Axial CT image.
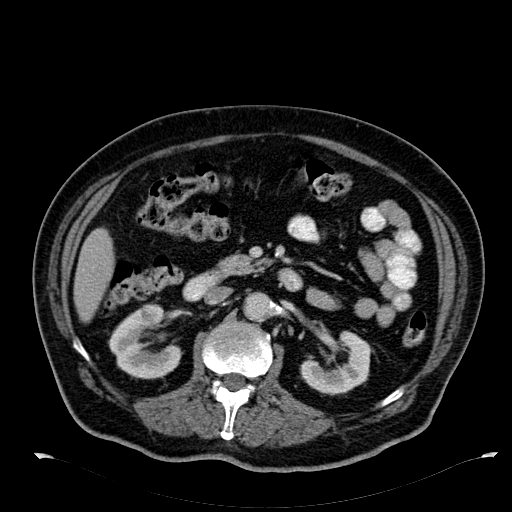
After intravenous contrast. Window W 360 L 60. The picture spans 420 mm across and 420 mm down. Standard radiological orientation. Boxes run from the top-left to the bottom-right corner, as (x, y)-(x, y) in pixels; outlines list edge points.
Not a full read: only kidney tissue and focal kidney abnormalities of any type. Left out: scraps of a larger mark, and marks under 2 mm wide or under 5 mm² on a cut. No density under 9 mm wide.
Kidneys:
Right kidney tissue: outline (145, 305) (160, 306) (163, 311) (163, 317) (160, 322) (156, 325) (153, 325) (152, 327) (147, 328) (141, 335) (139, 342) (144, 344) (143, 349) (154, 354) (155, 352) (160, 352) (164, 350) (168, 346) (176, 345) (182, 352) (182, 355) (180, 356) (179, 363) (173, 371) (169, 372) (163, 377) (154, 379) (141, 379) (138, 377) (133, 377) (131, 374) (123, 371) (118, 366) (117, 357) (113, 354) (110, 346) (112, 334) (115, 332) (118, 325) (132, 313), cut through its middle third. Left kidney tissue: outline (345, 330) (347, 332) (354, 333) (360, 336) (371, 346) (371, 364) (369, 365) (368, 377) (366, 382) (356, 386) (354, 389) (348, 391) (347, 393) (321, 393) (320, 391) (313, 389) (302, 378) (301, 364) (307, 360) (316, 361) (325, 371) (329, 371) (330, 369) (335, 369) (343, 366) (349, 361) (350, 357) (349, 348) (341, 344) (339, 340) (341, 332) (344, 332), at the level of its middle third.
[{"finding": "focal abnormality", "kidney": "right", "site": "anterior part", "size": "6 x 4 mm", "location": "(143, 310)-(150, 318)"}]
No focal abnormality is marked in the left kidney on this image.